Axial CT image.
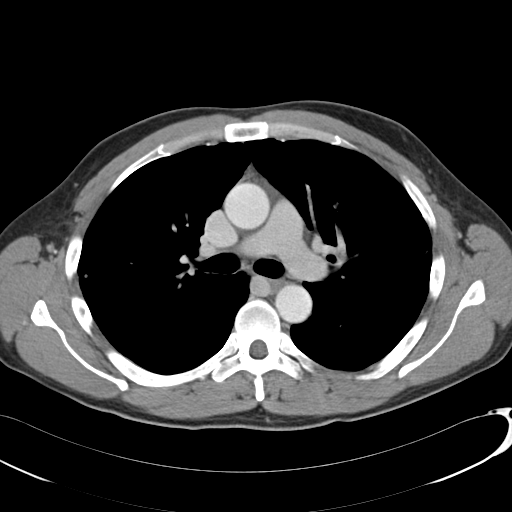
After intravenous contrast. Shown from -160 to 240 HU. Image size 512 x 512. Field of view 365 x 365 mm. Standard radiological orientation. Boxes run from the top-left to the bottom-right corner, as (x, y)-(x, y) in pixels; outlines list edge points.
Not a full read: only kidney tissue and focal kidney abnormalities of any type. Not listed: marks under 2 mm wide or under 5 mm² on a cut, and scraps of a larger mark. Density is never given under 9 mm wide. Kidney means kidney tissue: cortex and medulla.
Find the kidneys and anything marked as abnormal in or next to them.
The slice lies above the level of the kidneys, by about 18 cm; no kidney tissue is cut.